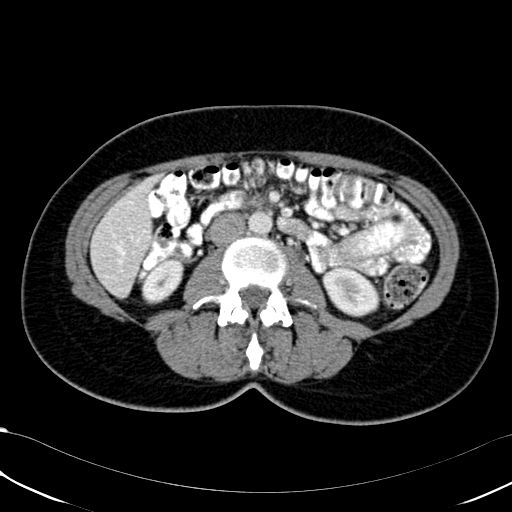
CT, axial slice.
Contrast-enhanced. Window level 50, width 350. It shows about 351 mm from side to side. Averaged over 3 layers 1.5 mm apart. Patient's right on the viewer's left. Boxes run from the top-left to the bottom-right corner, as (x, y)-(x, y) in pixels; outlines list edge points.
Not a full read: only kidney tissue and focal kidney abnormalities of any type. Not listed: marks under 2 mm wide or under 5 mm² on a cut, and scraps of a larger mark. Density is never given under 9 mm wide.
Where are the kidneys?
The right renal parenchyma is at (140, 258)-(186, 304), cut through its lower pole. Left kidney tissue: (320, 265)-(380, 319), cut through its lower pole.
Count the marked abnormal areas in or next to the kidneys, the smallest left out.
None.
No focal abnormality is marked in either kidney on this image.